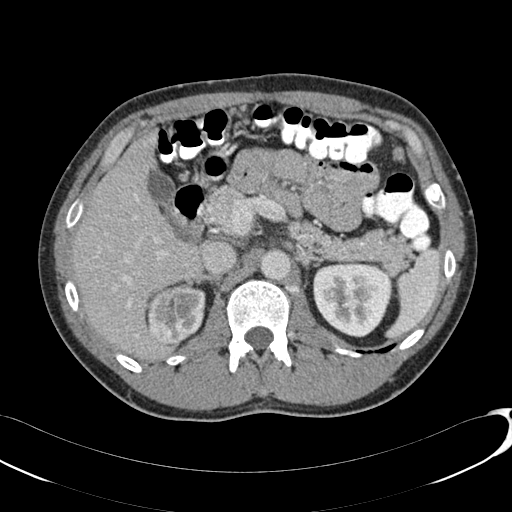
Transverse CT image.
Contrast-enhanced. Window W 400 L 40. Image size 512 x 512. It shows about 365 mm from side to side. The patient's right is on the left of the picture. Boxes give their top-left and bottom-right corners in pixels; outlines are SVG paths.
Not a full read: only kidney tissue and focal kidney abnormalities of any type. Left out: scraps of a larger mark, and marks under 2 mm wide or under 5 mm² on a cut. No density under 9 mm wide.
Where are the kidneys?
Right kidney tissue: outline M171 288L195 289L205 294L204 316L198 328L187 338L175 343L159 340L152 333L149 324L150 304L155 293L160 290Z, cut through its upper pole. Left kidney tissue: outline M353 264L370 265L371 267L379 268L381 271L389 276L391 281L390 302L387 305L382 320L380 321L379 325L375 330L370 332L368 335H364L363 337H353L352 335L345 334L344 332L332 327L325 320L321 312L318 310L314 295V278L316 277V274L320 269L325 267H331L332 265Z; the slice crosses its upper pole.
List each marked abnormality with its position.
No focal abnormality is marked in either kidney on this image.